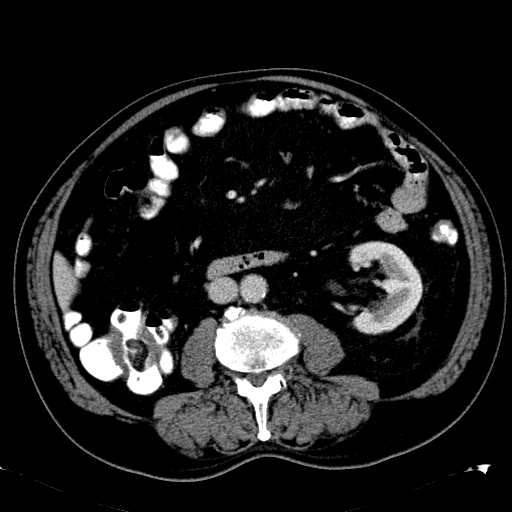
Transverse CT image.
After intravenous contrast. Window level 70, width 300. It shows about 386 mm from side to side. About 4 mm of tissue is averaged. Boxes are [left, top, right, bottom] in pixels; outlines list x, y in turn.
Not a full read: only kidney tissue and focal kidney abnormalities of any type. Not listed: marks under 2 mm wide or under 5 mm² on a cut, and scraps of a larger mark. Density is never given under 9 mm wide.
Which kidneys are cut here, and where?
The right renal fossa holds no kidney. Left kidney tissue: [348, 239, 424, 336]; the slice crosses its middle third.
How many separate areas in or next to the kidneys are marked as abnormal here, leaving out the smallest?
None to list on this cut.